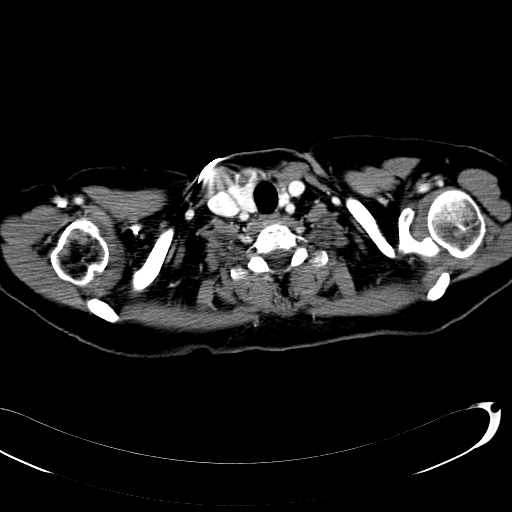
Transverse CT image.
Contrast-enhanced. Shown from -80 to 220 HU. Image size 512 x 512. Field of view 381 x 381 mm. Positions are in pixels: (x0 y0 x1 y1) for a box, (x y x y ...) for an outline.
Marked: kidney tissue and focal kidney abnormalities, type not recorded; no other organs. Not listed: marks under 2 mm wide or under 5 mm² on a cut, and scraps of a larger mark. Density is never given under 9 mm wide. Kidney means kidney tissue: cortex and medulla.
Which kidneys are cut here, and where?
This slice is roughly 28 cm above the level of the kidneys and shows no kidney.
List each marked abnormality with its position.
None.